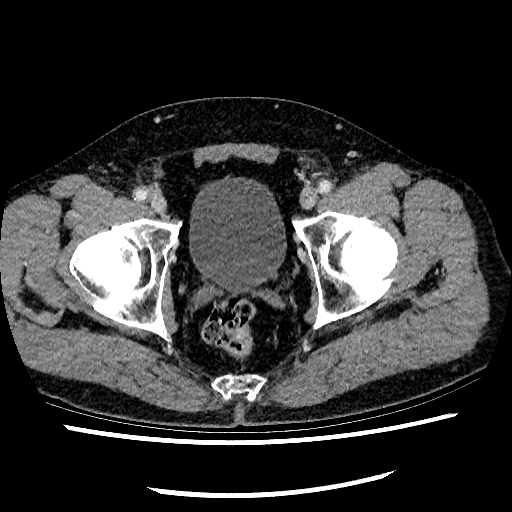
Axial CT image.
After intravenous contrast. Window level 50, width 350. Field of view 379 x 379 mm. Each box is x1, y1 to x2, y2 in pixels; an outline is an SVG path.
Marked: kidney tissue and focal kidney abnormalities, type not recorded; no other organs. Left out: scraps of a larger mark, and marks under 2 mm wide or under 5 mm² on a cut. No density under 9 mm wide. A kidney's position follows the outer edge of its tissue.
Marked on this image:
This slice is roughly 18 cm below the level of the kidneys and shows no kidney.